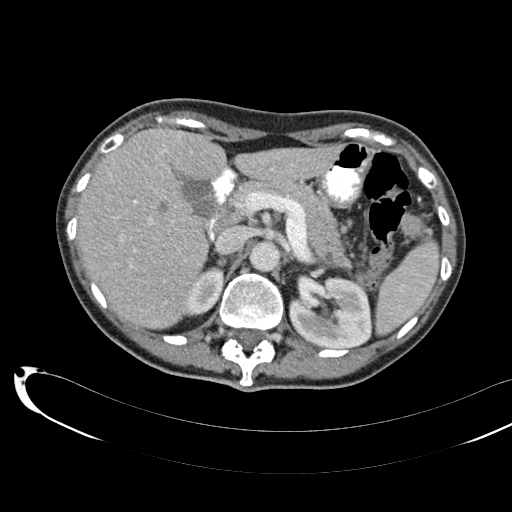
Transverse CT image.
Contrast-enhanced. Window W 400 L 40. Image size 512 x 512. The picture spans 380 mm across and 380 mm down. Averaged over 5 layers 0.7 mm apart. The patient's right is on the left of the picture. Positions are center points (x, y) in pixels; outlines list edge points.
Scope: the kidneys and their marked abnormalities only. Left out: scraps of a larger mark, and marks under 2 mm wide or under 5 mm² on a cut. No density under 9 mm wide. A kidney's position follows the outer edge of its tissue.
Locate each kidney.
Right kidney tissue: outline (210, 268) (220, 269) (220, 271) (223, 274) (222, 291) (216, 303) (205, 313) (193, 315) (185, 314) (185, 312) (182, 310) (182, 302) (185, 298) (186, 292) (189, 290) (191, 284) (195, 281) (199, 274), at the level of its upper pole. Left kidney tissue: outline (329, 279) (350, 280) (351, 282) (356, 283) (362, 288) (364, 288) (366, 295) (368, 296) (372, 321) (371, 338) (364, 344) (344, 349) (327, 348) (314, 344) (313, 342) (307, 341) (296, 331) (294, 326) (292, 325) (290, 309) (291, 303) (294, 300) (299, 300) (300, 302) (310, 306) (312, 310) (324, 318) (334, 317) (335, 311) (338, 310) (338, 306) (330, 293) (325, 288) (326, 280), at the level of its interpolar region.
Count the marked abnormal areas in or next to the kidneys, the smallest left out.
None.
No focal abnormality is marked in either kidney on this image.